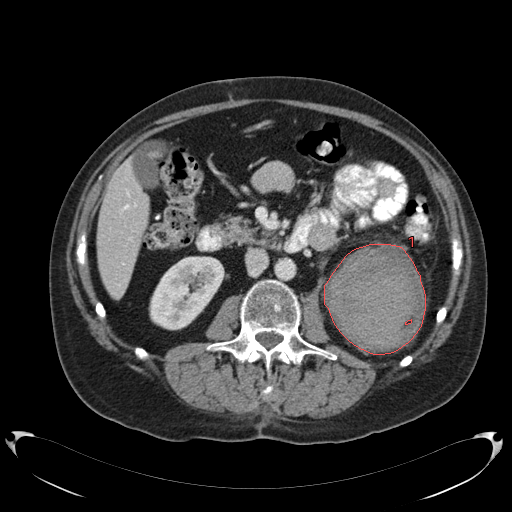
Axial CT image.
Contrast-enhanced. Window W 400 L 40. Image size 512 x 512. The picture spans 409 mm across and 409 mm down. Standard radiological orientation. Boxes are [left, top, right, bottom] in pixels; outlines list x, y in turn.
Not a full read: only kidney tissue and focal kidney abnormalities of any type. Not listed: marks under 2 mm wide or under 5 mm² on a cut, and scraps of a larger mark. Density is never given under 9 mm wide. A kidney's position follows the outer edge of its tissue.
Right kidney tissue: outline [190, 256, 207, 256, 219, 260, 220, 263, 223, 265, 225, 272, 223, 282, 202, 312, 187, 327, 177, 330, 170, 330, 160, 327, 151, 319, 151, 297, 153, 296, 155, 289, 158, 286, 160, 279, 163, 277, 163, 275, 180, 260]. On the left, this cut meets only the focal lesion; it joins the kidney tissue on other slices.
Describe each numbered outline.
1. The left kidney has a focal lesion of 8.6 x 8.0 cm, about 55 HU inside.